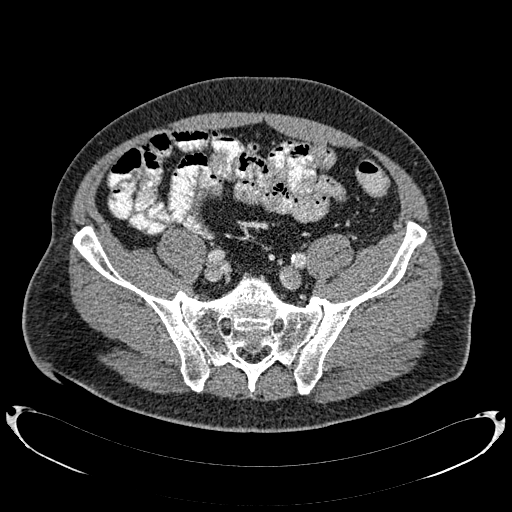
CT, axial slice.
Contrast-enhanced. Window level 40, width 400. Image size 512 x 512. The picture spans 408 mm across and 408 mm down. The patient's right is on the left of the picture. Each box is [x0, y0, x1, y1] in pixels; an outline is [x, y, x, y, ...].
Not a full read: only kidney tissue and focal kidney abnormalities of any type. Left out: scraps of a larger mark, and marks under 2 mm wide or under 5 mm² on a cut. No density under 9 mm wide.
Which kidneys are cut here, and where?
No kidney is on this slice, which lies about 5 cm below the level of the kidneys.
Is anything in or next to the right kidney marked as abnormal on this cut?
No.
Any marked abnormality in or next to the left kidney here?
No.